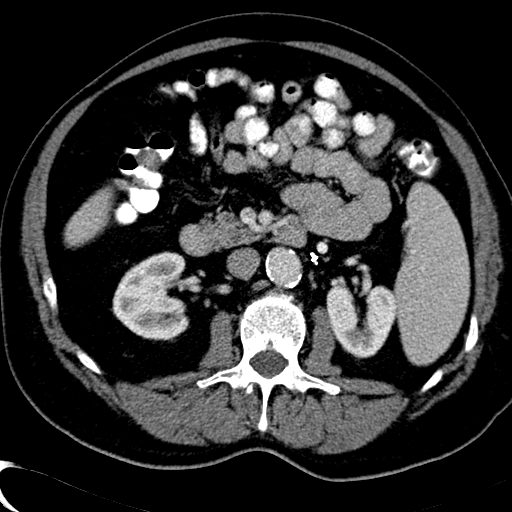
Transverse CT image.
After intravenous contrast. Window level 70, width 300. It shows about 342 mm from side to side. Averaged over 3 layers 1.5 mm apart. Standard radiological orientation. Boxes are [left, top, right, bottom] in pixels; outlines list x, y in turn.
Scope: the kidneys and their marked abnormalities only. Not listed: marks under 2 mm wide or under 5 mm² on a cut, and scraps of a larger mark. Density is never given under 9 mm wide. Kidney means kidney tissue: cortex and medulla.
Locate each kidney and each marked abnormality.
The right renal parenchyma is at [111, 251, 191, 342]; the slice crosses its mid portion. Left kidney [325, 285, 398, 360].
No focal lesion is recorded in either kidney on this cut.